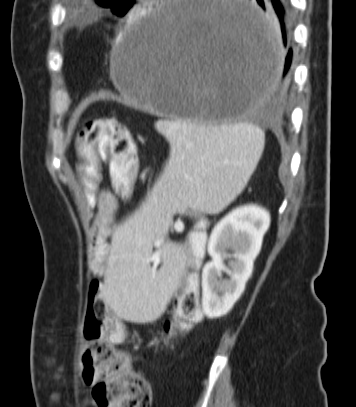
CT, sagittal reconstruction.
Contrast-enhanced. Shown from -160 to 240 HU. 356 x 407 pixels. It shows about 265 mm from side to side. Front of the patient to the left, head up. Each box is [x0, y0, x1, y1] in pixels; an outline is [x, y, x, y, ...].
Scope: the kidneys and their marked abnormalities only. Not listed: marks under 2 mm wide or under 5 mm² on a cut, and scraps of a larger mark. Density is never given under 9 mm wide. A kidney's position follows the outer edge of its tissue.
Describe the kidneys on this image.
Left kidney tissue: outline [245, 204, 262, 207, 267, 210, 270, 215, 270, 225, 264, 235, 262, 246, 257, 257, 252, 275, 245, 285, 243, 294, 235, 302, 233, 308, 228, 314, 218, 318, 209, 318, 204, 313, 202, 307, 203, 297, 201, 277, 203, 268, 206, 263, 213, 258, 209, 254, 208, 250, 210, 234, 215, 224, 223, 216, 235, 208].
No focal lesion is recorded in the left kidney on this cut.